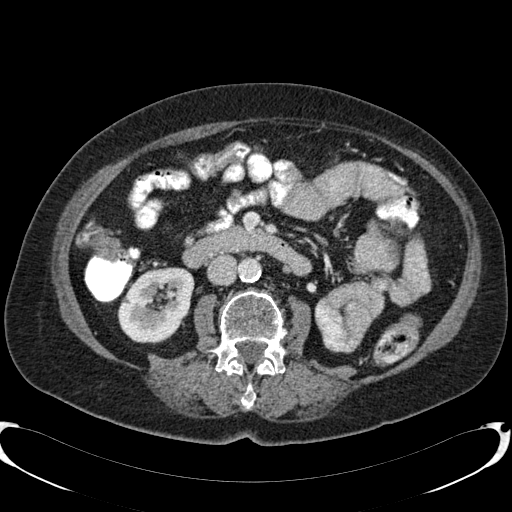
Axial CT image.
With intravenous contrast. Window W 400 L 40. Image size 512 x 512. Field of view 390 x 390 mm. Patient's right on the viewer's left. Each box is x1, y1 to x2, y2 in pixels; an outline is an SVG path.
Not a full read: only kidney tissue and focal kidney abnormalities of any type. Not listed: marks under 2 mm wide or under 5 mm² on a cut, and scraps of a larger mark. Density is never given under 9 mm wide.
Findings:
The right renal parenchyma is at x1=117 y1=266 x2=196 y2=345. The left kidney is absent.
[{"finding": "focal lesion", "kidney": "right", "site": "lateral part", "size": "0.7 x 0.5 cm", "location": "x1=120 y1=295 x2=132 y2=305"}]